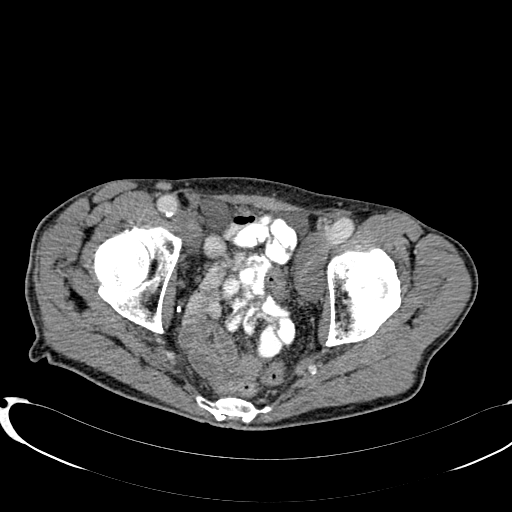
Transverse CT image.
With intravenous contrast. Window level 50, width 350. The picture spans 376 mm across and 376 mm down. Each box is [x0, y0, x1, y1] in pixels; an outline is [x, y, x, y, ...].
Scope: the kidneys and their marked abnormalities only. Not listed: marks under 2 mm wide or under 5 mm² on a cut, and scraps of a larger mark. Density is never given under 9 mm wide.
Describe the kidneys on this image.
This slice is roughly 17 cm below the level of the kidneys and shows no kidney.